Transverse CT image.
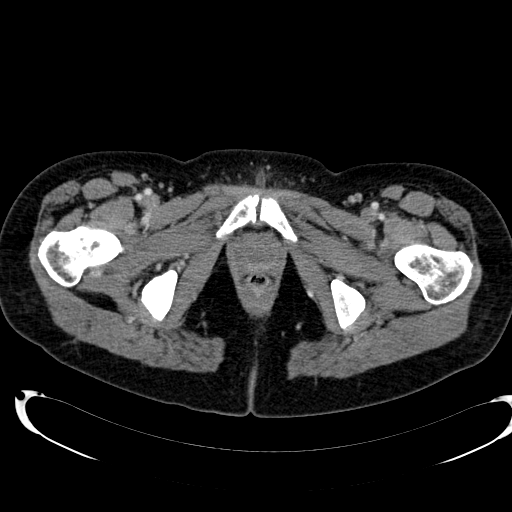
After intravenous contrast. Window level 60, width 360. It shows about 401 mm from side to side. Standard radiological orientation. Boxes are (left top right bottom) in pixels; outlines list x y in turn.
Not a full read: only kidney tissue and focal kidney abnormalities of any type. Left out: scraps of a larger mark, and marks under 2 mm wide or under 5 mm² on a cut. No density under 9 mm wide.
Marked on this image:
The slice lies below the level of the kidneys, by roughly 17 cm; no kidney tissue is cut.